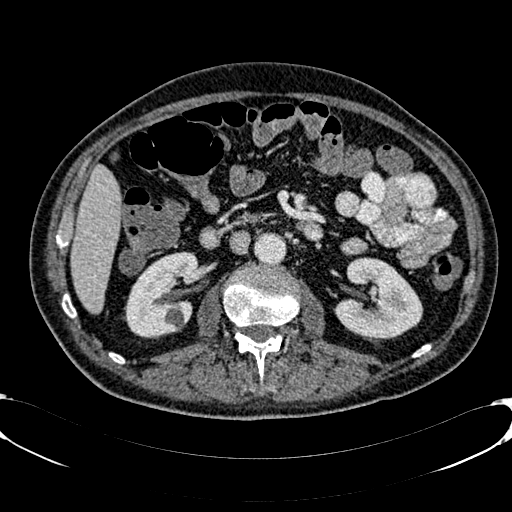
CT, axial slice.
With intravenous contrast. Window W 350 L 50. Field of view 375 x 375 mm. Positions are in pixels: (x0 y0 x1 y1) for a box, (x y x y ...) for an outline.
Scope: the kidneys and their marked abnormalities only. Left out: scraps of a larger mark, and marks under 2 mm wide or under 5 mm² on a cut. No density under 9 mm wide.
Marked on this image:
Right kidney tissue: outline (179 253 193 254 197 258 198 266 196 271 191 276 177 277 171 280 165 289 165 297 160 301 172 303 176 301 186 300 190 302 192 307 188 322 184 324 184 316 181 312 183 308 180 305 177 305 169 310 164 318 166 322 174 326 176 331 167 335 155 335 148 337 138 336 129 328 126 320 127 303 130 293 139 277 148 267 155 262 170 255); the slice crosses its interpolar region. The left renal parenchyma is at (333 255 425 340), at the level of its interpolar region.
Focal abnormality of the right kidney, posteromedial part, 19 mm, at (163 304 185 332); mean about 15 HU, hypodense to the adjacent parenchyma (140 HU).
No focal abnormality is recorded in the left kidney on this cut.